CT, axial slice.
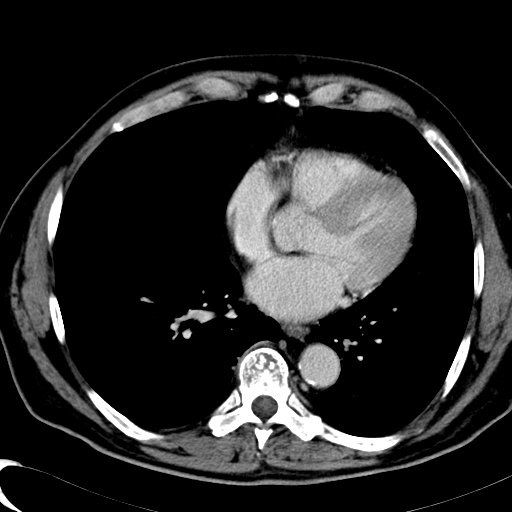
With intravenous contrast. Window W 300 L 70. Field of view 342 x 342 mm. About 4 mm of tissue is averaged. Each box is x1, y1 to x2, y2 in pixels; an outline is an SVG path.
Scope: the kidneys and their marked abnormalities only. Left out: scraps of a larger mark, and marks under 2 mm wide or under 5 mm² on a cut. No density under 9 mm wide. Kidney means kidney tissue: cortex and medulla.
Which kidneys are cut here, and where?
The slice lies above the level of the kidneys, by roughly 10 cm; no kidney tissue is cut.
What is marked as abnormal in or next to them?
None.